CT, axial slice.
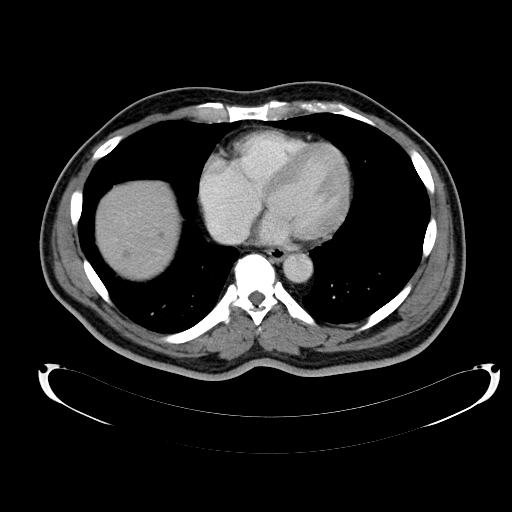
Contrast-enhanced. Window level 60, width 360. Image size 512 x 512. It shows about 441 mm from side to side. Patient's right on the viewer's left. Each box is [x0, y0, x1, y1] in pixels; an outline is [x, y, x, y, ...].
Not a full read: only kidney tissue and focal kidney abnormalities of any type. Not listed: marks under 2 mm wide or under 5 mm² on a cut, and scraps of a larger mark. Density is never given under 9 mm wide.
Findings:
No kidney is on this slice, which lies about 7 cm above the level of the kidneys.